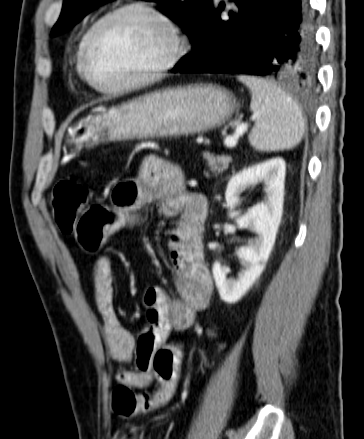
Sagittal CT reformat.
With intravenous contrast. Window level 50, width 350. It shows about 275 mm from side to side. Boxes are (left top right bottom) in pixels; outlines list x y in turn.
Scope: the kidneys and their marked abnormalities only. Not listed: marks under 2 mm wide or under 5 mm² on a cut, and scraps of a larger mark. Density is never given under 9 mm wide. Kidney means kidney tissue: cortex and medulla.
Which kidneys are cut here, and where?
Left kidney tissue: (211 156 288 306).
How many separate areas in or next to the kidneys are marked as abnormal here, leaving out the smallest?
None to list on this cut.